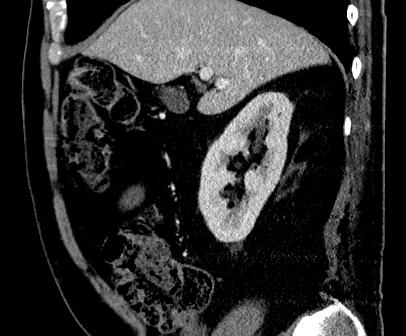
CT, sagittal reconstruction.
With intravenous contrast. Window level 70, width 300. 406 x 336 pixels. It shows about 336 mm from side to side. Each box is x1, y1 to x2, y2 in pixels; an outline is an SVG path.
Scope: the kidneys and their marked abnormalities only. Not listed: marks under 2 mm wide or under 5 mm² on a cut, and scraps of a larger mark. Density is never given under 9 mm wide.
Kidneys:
Right kidney tissue: outline M268 91H274L283 95L292 103V119L290 121V127L287 137V153L285 162L275 188L272 191L256 223L248 235L239 241H220L214 236L208 227L205 222L201 208L199 206L202 167L211 146L231 121L255 97Z.
The right kidney shows no marked lesion here.